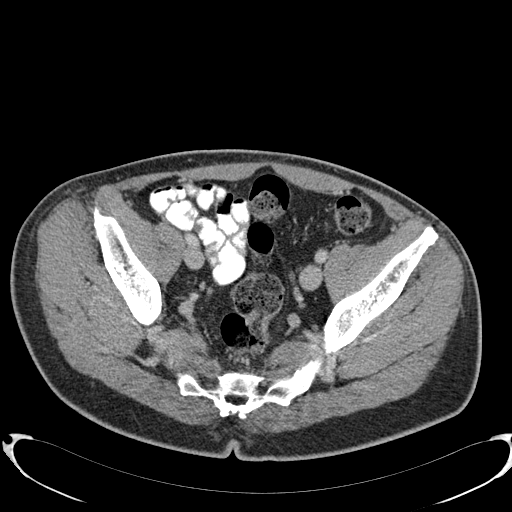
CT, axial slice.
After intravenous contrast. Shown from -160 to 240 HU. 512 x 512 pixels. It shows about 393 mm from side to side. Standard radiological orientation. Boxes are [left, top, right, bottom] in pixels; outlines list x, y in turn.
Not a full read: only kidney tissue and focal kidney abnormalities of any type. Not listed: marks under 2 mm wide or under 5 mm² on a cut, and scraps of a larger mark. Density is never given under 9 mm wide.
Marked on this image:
The slice lies below the level of the kidneys, by roughly 11 cm; no kidney tissue is cut.